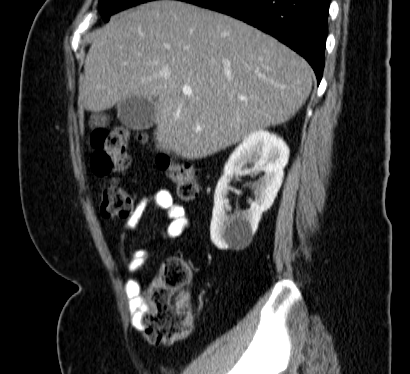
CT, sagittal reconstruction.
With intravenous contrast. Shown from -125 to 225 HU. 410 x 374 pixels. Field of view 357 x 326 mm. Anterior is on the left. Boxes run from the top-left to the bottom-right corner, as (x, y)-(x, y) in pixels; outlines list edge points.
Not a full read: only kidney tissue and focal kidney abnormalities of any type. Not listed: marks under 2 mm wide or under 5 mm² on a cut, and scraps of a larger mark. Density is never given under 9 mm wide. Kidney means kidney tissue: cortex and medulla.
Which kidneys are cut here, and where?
Right kidney tissue: outline (259, 130) (278, 136) (287, 144) (290, 153) (288, 163) (284, 168) (284, 178) (273, 203) (262, 216) (255, 233) (249, 222) (240, 216) (240, 210) (246, 210) (250, 206) (250, 202) (254, 198) (255, 185) (263, 176) (264, 173) (262, 171) (255, 173) (253, 170) (254, 165) (247, 164) (243, 168) (242, 173) (240, 175) (237, 175) (233, 179) (229, 184) (226, 197) (226, 211) (233, 215) (234, 218) (228, 219) (224, 222) (225, 231) (223, 237) (229, 250) (222, 250) (215, 245) (210, 237) (210, 223) (212, 218) (213, 207) (215, 205) (215, 192) (217, 184) (224, 172) (225, 165) (229, 157) (236, 147) (251, 133).
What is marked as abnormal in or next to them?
Abnormality of the right kidney, lower third, 30 x 28 mm, outline (234, 217) (242, 217) (247, 219) (250, 222) (253, 230) (253, 239) (251, 243) (242, 251) (236, 251) (228, 248) (227, 244) (223, 238) (225, 229) (224, 221) (227, 219) (232, 219); about 10 HU inside, lower than the kidney tissue beside it (about 130 HU).